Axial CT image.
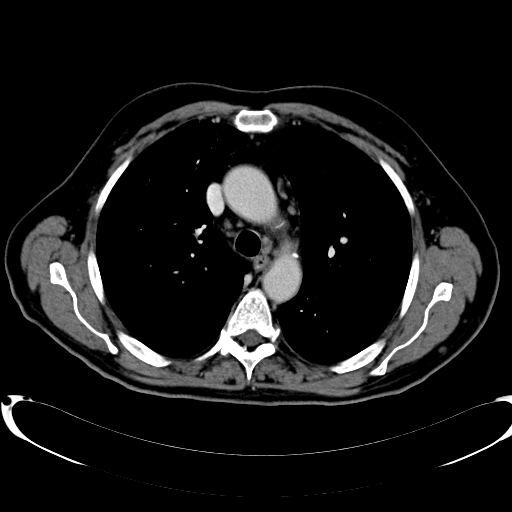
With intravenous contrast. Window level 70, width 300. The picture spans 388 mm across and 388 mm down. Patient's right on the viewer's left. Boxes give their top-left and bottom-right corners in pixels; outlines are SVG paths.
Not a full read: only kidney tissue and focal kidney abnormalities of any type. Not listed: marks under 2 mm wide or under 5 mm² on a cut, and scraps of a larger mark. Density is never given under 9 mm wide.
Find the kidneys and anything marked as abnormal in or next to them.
The slice lies above the level of the kidneys, by roughly 21 cm; no kidney tissue is cut.